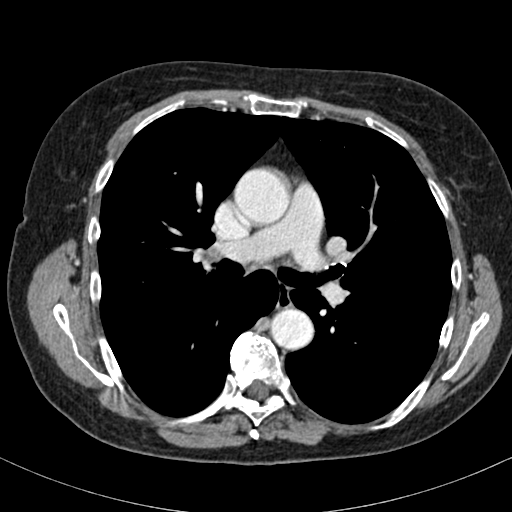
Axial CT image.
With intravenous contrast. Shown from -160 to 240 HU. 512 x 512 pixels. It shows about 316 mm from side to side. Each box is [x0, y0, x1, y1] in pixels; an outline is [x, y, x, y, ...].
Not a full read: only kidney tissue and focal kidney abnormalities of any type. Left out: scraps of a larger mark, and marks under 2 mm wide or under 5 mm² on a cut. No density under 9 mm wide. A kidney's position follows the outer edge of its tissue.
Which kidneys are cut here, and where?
This slice is about 9 cm above the level of the kidneys and shows no kidney.
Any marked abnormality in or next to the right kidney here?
No.
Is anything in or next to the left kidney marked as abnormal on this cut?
No.